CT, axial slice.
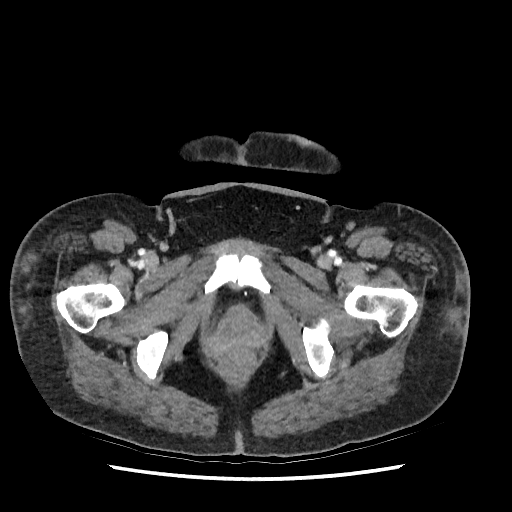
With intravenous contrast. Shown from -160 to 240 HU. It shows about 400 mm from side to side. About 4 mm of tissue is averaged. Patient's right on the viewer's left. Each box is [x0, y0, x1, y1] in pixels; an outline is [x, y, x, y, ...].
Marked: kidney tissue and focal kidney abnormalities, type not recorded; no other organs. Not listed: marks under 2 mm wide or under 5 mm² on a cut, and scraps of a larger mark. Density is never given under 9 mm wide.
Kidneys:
The slice lies below the level of the kidneys, by about 16 cm; no kidney tissue is cut.